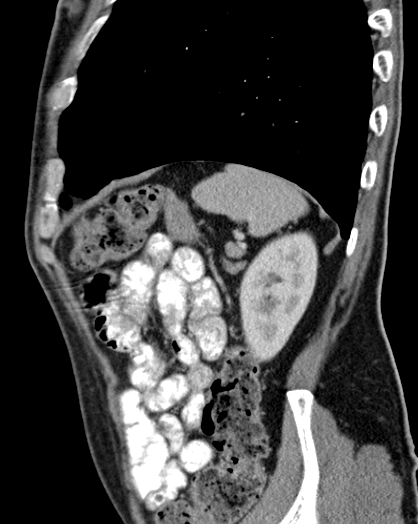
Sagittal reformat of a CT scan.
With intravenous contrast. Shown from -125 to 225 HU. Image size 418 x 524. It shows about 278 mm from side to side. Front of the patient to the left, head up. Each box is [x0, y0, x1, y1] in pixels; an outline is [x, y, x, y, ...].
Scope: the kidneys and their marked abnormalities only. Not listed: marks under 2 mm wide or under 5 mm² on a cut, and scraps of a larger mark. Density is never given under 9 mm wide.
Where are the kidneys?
Left kidney tissue: [238, 230, 320, 363].
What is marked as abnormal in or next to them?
No focal abnormality is marked in the left kidney on this image.